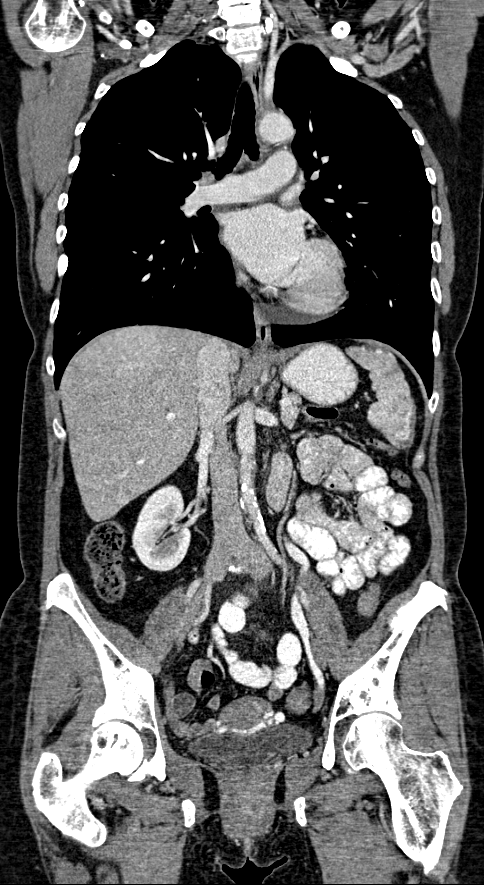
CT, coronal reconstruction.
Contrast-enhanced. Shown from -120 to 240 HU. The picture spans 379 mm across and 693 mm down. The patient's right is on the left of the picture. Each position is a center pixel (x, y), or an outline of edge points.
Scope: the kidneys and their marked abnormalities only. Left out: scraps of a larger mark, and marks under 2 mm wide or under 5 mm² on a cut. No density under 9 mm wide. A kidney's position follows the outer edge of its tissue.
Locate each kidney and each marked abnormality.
Right kidney tissue: outline (170, 486) (174, 486) (179, 489) (183, 502) (183, 510) (178, 517) (178, 520) (175, 525) (169, 525) (167, 527) (164, 527) (158, 533) (156, 543) (169, 544) (173, 536) (184, 527) (189, 530) (190, 538) (188, 549) (182, 561) (175, 568) (171, 569) (168, 572) (158, 572) (146, 566) (141, 561) (135, 545) (134, 532) (137, 528) (140, 519) (140, 513) (143, 510) (147, 501) (153, 494) (155, 494) (165, 487). The left kidney is not seen on this cut.
No focal abnormality is marked in the right kidney on this image.